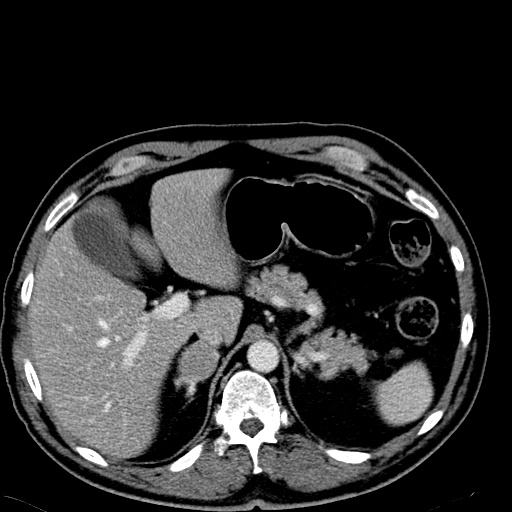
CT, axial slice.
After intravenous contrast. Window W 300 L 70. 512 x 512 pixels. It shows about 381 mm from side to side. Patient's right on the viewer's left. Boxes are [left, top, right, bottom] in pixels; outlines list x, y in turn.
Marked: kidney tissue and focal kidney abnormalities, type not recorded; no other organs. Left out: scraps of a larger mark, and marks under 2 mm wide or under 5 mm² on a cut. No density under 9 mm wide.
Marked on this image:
The slice lies above the level of the kidneys, by less than 3 cm; no kidney tissue is cut.